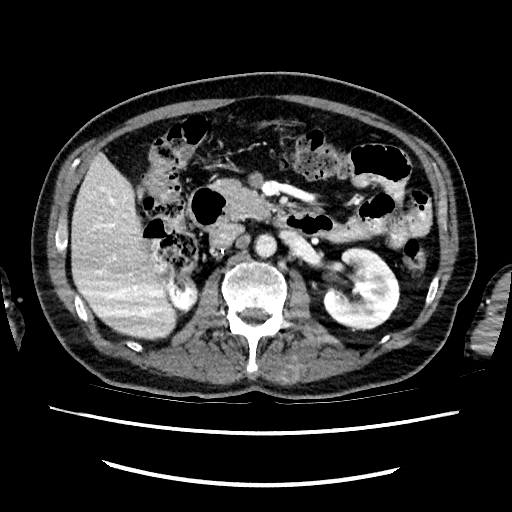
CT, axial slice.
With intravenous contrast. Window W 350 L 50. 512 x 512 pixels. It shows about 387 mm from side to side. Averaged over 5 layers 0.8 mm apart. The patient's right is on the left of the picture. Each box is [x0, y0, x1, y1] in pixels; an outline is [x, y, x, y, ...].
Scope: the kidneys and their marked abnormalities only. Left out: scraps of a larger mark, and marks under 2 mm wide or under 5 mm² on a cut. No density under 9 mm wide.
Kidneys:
There is no right kidney. Left kidney [322, 247, 401, 330]; the slice crosses its interpolar region.
No focal lesion is recorded in the left kidney on this cut.